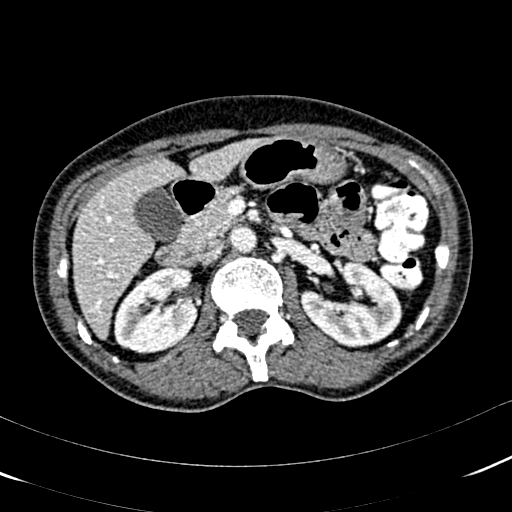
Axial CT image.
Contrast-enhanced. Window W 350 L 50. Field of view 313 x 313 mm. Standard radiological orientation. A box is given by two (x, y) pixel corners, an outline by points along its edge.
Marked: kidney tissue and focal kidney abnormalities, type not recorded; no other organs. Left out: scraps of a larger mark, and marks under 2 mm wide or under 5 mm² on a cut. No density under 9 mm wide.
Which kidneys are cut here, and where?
The right renal parenchyma is at (112, 267)-(199, 356); the slice crosses its interpolar region. Left kidney (299, 261)-(404, 349); the slice crosses its interpolar region.
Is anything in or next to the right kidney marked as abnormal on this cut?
No. The right kidney shows no marked focal lesion here.
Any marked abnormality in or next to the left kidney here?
No. No focal abnormality is marked in the left kidney on this image.